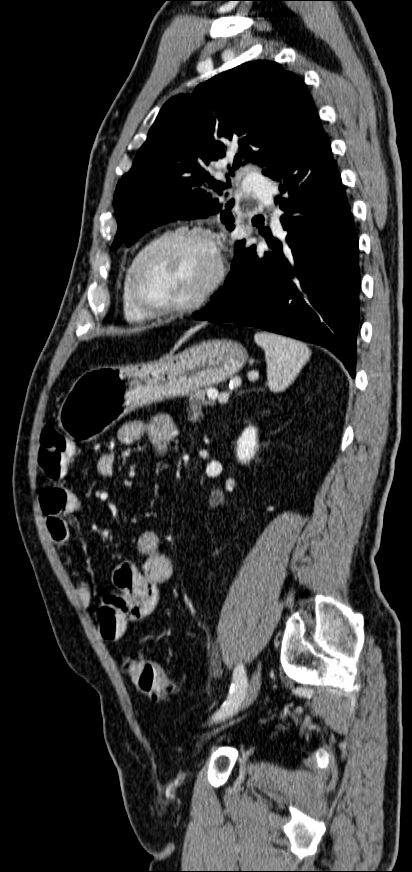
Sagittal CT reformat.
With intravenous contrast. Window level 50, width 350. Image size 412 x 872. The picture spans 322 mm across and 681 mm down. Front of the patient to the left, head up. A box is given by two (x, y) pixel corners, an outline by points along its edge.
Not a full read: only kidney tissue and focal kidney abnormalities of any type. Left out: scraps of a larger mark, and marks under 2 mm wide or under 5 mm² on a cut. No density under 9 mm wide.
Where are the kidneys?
Left kidney (235, 426)-(259, 465).
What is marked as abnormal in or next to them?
No focal abnormality is marked in the left kidney on this image.